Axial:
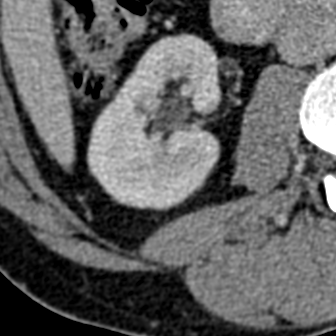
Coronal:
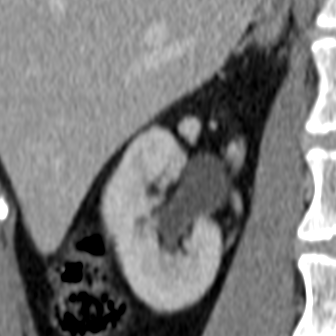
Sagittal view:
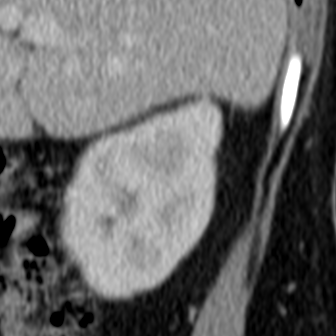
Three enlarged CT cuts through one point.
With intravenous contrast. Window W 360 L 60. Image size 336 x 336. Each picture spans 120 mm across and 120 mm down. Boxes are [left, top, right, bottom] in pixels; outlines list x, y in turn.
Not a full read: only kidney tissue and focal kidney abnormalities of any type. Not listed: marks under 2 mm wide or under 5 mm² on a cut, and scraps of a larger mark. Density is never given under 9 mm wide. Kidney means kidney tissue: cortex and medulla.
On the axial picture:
The right renal parenchyma is at [84, 33, 223, 210].
| Finding | Site and notes | Size | Density | Location |
|---|---|---|---|---|
| lesion, right kidney | - | 6 x 4 mm | - | [133, 99, 150, 117] |
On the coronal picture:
Right kidney [100, 125, 224, 317].
| Finding | Site and notes | Size | Density | Location |
|---|---|---|---|---|
| lesion, right kidney | - | 6 x 5 mm | - | [133, 215, 151, 235] |
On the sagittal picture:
Right kidney [60, 101, 223, 300].
| Finding | Site and notes | Size | Density | Location |
|---|---|---|---|---|
| lesion, right kidney | anterior part | 6 x 4 mm | - | [100, 215, 116, 235] |
Axial [133, 99, 150, 117], coronal [133, 215, 151, 235] and sagittal [100, 215, 116, 235] show the same lesion: right kidney, anterolateral part, at the junction of the lower pole and interpolar region, 5 mm wide, 5 mm deep and 6 mm tall on these cuts.